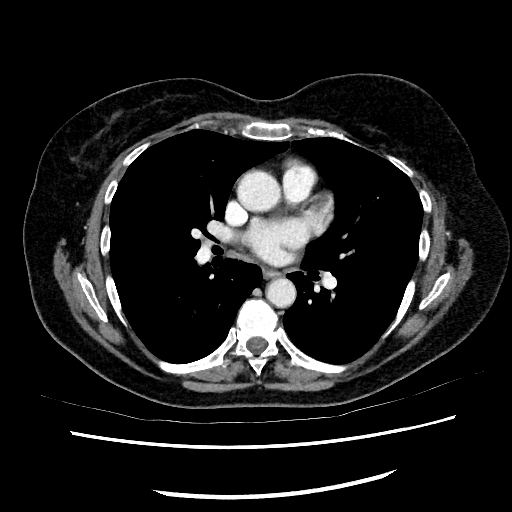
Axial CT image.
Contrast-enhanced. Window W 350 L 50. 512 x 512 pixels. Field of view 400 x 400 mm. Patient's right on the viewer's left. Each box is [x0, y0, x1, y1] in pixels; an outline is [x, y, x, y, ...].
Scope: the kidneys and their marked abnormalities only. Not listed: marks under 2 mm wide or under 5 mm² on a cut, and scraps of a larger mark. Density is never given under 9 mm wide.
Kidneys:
No kidney is on this slice, which lies roughly 11 cm above the level of the kidneys.